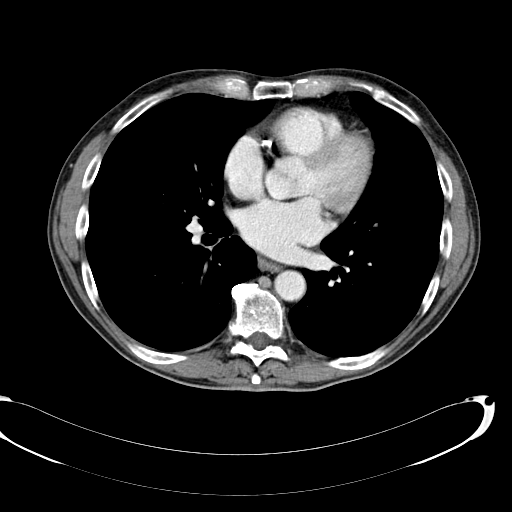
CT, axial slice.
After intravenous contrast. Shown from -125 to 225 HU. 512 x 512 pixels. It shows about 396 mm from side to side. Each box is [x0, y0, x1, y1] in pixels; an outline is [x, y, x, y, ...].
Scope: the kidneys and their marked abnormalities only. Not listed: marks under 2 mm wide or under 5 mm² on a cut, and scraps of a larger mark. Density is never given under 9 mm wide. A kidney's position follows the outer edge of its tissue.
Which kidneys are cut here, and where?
The slice lies above the level of the kidney, by roughly 10 cm; no kidney tissue is cut.
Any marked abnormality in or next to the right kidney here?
No.
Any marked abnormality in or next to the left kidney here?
No.